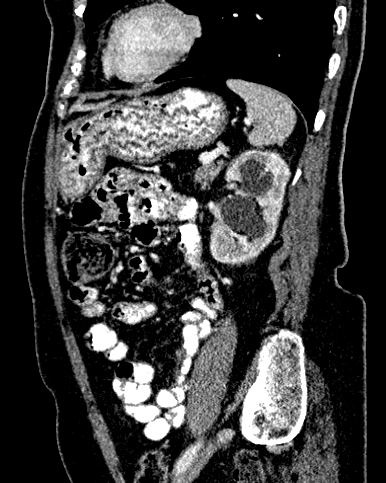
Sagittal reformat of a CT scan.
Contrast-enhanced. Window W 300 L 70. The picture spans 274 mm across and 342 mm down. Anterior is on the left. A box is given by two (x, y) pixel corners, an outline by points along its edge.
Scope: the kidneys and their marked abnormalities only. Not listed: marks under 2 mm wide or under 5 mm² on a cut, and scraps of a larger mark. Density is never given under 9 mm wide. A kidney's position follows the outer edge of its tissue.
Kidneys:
Left kidney (208, 148)-(292, 266).
No focal abnormality is marked in the left kidney on this image.